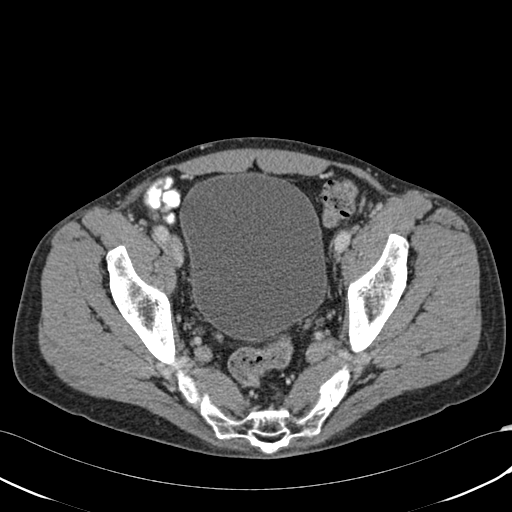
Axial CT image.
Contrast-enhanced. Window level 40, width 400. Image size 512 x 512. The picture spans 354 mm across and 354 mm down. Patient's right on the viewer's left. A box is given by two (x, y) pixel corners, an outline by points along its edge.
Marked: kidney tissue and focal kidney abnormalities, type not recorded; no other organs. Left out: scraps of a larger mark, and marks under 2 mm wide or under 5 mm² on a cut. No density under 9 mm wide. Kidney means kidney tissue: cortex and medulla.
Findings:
No kidney is on this slice, which lies roughly 12 cm below the level of the kidneys.